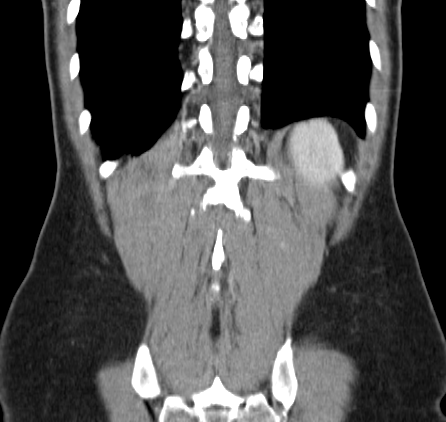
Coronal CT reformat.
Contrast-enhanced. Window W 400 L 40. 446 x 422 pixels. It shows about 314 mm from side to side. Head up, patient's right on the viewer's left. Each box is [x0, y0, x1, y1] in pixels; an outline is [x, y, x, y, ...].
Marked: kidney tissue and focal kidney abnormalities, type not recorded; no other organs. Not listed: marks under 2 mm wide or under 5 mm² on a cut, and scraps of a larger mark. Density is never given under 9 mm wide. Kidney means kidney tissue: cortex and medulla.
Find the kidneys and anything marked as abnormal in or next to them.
The right kidney is not seen on this cut. Left kidney tissue: outline [311, 120, 326, 120, 330, 124, 337, 135, 340, 148, 343, 153, 343, 167, 335, 181, 331, 184, 322, 186, 320, 188, 313, 188, 310, 186, 297, 173, 296, 166, 291, 157, 291, 153, 288, 146, 288, 139, 292, 130].
No focal lesion is recorded in the left kidney on this cut.